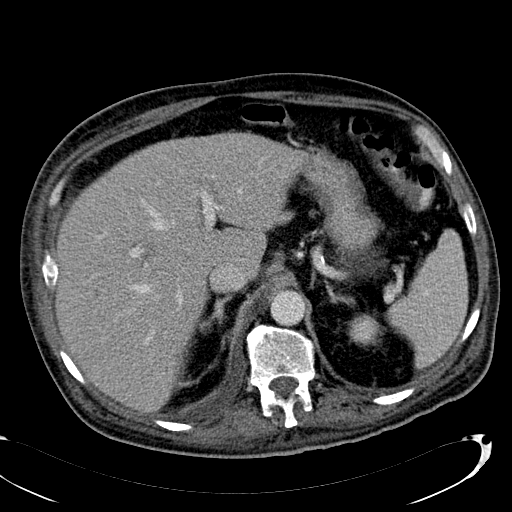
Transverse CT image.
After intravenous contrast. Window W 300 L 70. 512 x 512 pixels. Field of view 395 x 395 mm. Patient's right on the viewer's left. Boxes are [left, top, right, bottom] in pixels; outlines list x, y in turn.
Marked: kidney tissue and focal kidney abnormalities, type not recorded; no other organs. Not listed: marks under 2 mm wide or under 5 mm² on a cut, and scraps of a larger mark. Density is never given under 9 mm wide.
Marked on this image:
No right kidney on this image. Left kidney tissue: [347, 313, 383, 347]; the slice crosses its upper third.
The left kidney shows no marked focal abnormality here.